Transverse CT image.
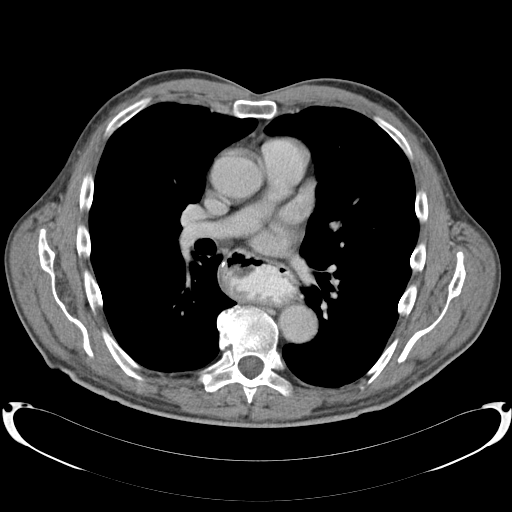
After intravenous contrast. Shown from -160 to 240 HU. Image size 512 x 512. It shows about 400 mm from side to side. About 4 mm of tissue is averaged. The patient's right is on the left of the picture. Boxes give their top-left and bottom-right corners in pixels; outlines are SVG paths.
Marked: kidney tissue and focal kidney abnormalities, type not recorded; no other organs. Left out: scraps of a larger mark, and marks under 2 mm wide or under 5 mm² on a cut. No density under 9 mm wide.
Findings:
No kidney is on this slice, which lies roughly 8 cm above the level of the kidneys.